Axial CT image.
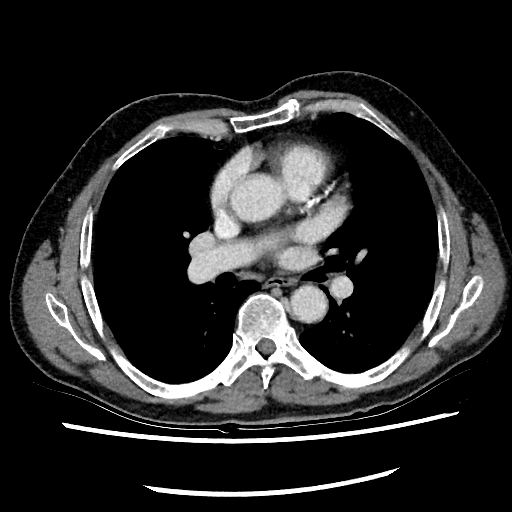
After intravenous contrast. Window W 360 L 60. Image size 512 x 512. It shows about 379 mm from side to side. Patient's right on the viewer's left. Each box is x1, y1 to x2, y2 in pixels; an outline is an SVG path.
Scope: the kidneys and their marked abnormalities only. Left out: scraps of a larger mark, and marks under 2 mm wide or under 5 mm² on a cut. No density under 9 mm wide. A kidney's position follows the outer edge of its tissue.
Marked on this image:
No kidney is on this slice, which lies roughly 15 cm above the level of the kidneys.